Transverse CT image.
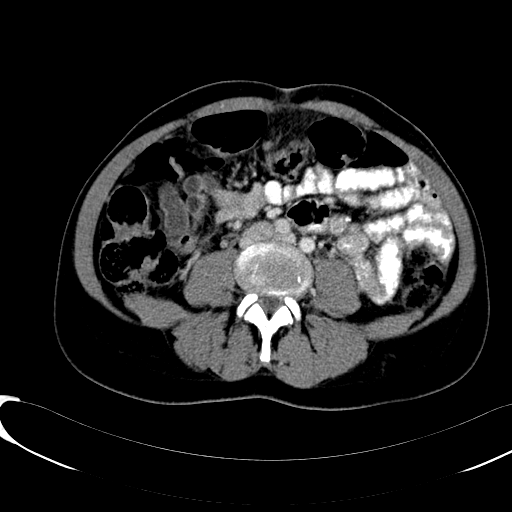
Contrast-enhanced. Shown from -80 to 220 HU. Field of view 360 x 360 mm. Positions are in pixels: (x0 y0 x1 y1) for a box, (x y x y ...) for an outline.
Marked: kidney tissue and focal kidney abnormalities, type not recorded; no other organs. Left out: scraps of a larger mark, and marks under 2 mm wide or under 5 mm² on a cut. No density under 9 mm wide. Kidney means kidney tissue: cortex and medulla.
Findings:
The slice lies below the level of the kidneys, by less than 3 cm; no kidney tissue is cut.